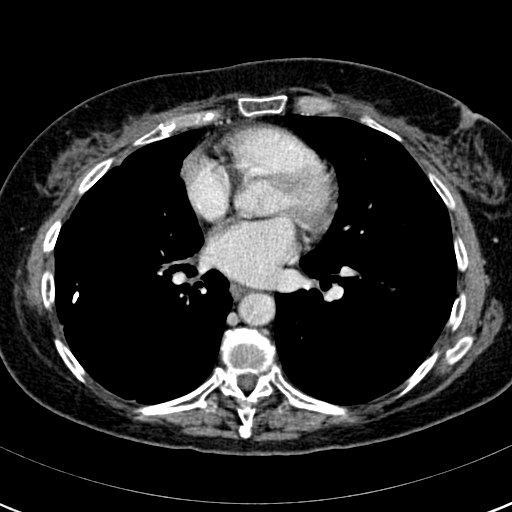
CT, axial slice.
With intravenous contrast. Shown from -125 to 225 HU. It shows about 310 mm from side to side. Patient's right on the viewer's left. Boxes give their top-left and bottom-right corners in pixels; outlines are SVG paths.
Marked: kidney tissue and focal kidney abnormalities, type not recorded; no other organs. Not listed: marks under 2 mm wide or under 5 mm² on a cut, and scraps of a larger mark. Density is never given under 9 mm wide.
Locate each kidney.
No kidney is on this slice, which lies roughly 10 cm above the level of the kidneys.
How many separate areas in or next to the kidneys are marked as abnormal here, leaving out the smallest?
None.